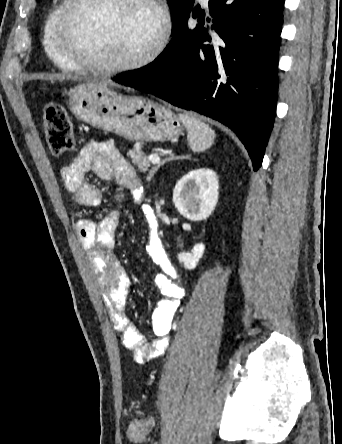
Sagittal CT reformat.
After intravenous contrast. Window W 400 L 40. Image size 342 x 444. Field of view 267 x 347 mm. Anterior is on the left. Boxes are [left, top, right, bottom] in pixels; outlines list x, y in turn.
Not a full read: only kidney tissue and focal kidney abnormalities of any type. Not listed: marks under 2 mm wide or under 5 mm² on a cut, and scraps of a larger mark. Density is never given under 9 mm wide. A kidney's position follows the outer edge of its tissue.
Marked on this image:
Left kidney tissue: in two parts, outline [198, 169, 209, 169, 213, 171, 219, 178, 219, 182, 221, 185, 219, 189, 220, 196, 216, 211, 209, 216, 209, 219, 207, 221, 184, 218, 179, 213, 173, 203, 174, 189, 180, 178, 186, 173] and outline [197, 243, 203, 243, 204, 244, 203, 249, 205, 251, 201, 257, 200, 263, 192, 268, 184, 267, 178, 261, 177, 255, 180, 254, 181, 252, 188, 252, 191, 249, 191, 247].
No abnormality is recorded in the left kidney on this cut.